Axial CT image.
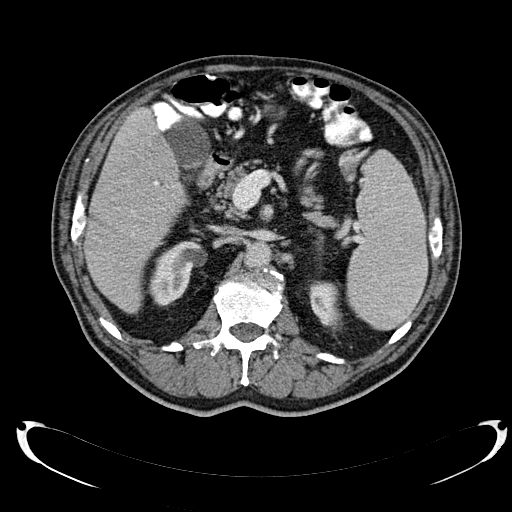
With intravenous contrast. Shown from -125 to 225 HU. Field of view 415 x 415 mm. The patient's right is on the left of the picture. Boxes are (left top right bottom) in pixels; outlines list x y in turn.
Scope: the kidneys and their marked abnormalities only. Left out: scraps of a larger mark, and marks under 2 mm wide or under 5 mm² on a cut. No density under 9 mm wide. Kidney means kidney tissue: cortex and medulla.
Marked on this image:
Right kidney tissue: outline (181 241 194 241 202 247 198 251 188 249 183 254 185 259 187 261 191 261 194 264 194 267 189 279 188 286 181 296 171 304 158 305 156 303 159 302 154 300 151 293 152 274 158 258 165 251), at the level of its upper pole. Left kidney tissue: (308 281 341 330), cut through its upper pole.
- 20 x 16 mm abnormality of the right kidney, anteromedial part, at (182 247 208 268); attenuation near 10 HU, lower than the kidney tissue beside it (about 115 HU).
- Abnormality of the left kidney, at (314 297 320 304); under 5 mm on this cut.